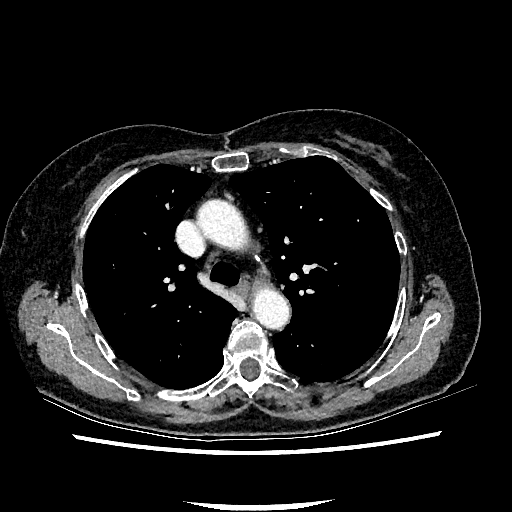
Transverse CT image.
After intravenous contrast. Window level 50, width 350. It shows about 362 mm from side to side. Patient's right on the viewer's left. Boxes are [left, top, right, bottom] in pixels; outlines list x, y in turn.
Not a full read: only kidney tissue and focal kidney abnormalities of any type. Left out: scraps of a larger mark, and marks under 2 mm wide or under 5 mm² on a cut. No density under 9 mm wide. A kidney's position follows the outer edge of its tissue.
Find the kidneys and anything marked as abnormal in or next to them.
The slice lies above the level of the kidneys, by about 18 cm; no kidney tissue is cut.